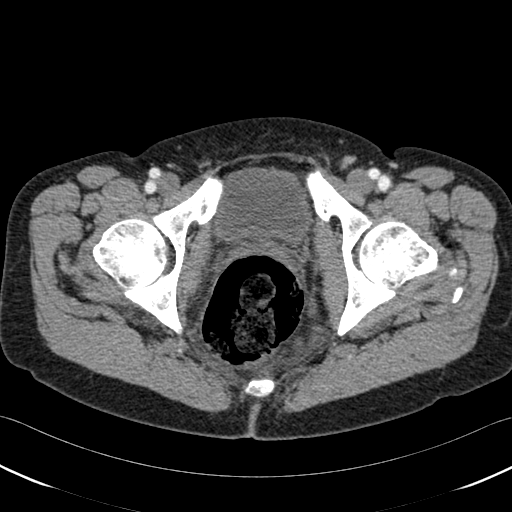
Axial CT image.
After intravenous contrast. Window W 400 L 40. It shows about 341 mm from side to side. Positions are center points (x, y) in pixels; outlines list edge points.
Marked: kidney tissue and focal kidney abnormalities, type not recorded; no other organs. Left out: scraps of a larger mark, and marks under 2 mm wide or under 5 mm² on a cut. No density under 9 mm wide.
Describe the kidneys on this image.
The slice lies below the level of the kidneys, by roughly 19 cm; no kidney tissue is cut.